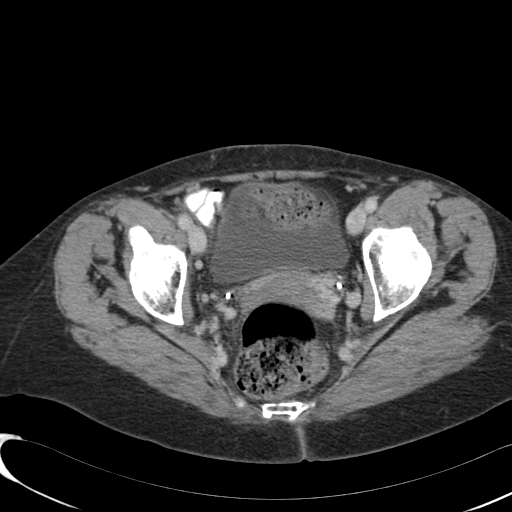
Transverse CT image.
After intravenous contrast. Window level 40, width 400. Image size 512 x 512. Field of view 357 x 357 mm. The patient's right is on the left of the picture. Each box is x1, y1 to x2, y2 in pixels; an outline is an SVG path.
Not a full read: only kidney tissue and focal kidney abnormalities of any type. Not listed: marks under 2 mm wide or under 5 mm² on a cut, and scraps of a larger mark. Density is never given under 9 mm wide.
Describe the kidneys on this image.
No kidney is on this slice, which lies roughly 14 cm below the level of the kidneys.